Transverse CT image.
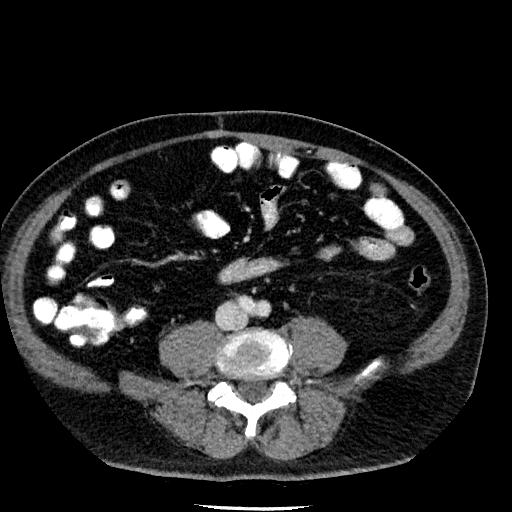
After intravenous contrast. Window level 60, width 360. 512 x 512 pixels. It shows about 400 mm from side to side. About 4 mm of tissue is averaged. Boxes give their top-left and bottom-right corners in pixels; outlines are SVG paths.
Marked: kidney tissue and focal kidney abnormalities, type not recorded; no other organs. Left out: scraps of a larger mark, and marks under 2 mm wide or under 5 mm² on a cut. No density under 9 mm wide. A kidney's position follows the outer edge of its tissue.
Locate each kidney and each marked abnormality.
No kidney is on this slice, which lies less than 3 cm below the level of the kidney.